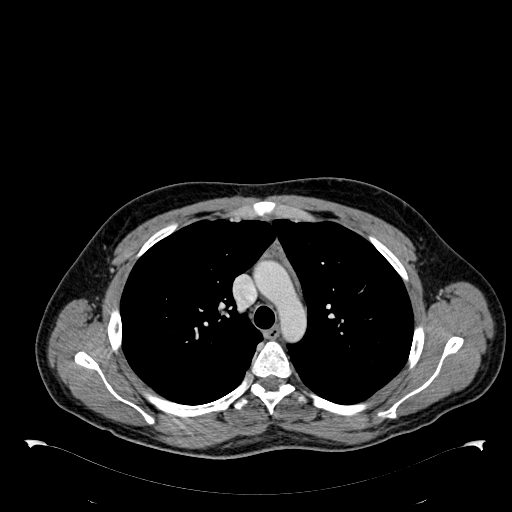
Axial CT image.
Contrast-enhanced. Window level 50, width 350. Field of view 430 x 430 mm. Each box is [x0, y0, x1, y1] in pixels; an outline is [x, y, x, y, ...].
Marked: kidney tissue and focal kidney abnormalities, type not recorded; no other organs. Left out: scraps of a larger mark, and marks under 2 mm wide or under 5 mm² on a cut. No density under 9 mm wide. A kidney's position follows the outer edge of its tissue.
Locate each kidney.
The slice lies above the level of the kidneys, by about 19 cm; no kidney tissue is cut.
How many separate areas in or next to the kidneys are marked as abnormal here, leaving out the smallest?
None.